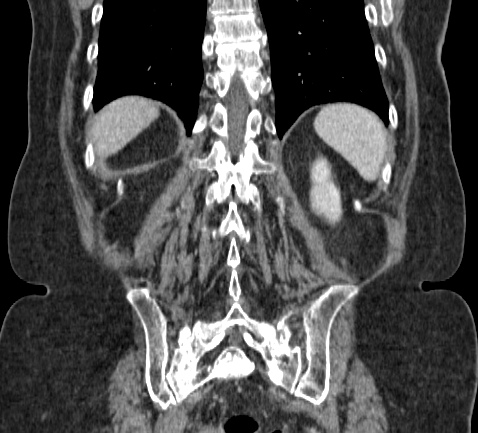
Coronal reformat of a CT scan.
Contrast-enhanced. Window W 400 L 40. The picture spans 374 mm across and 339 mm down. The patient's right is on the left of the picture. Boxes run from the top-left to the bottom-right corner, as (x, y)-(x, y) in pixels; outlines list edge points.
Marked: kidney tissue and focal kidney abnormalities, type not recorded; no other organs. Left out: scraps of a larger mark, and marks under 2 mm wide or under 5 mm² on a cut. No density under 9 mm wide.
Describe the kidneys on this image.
No right kidney on this image. Left kidney (307, 153)-(346, 226).
No lesion is recorded in the left kidney on this cut.